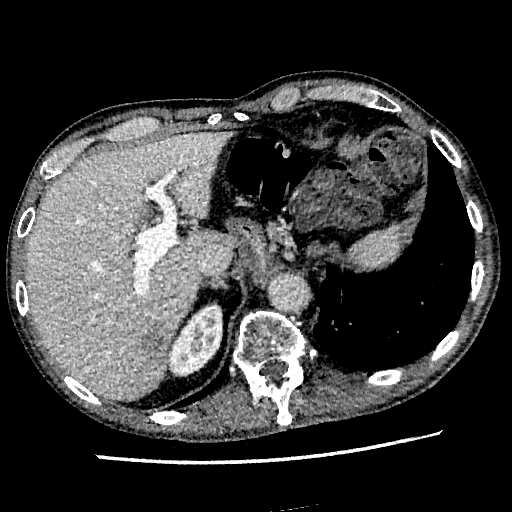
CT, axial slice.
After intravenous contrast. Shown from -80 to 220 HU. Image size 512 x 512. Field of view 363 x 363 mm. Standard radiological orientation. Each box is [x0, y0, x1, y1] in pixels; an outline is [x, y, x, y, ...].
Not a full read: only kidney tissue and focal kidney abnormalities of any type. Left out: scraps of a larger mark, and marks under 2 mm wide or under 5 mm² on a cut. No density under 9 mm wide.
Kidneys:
Right kidney [166, 303, 225, 378]; the slice crosses its upper third. The left kidney is not seen on this cut.
No lesion is recorded in the right kidney on this cut.